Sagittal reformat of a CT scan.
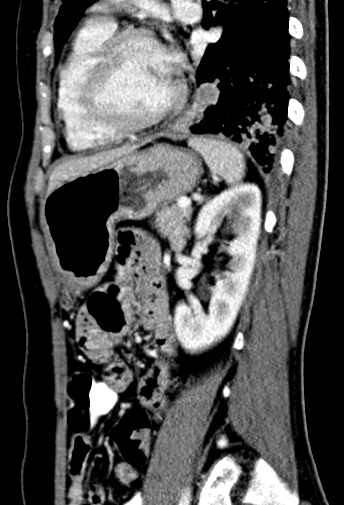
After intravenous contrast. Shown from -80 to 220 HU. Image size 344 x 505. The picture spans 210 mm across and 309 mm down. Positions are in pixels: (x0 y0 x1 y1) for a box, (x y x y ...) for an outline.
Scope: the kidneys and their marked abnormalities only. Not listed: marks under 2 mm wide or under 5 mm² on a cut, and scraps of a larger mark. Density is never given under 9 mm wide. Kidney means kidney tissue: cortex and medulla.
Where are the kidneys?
Left kidney tissue: (172 181 263 353).
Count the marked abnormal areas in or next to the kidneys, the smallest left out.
None to list on this cut.